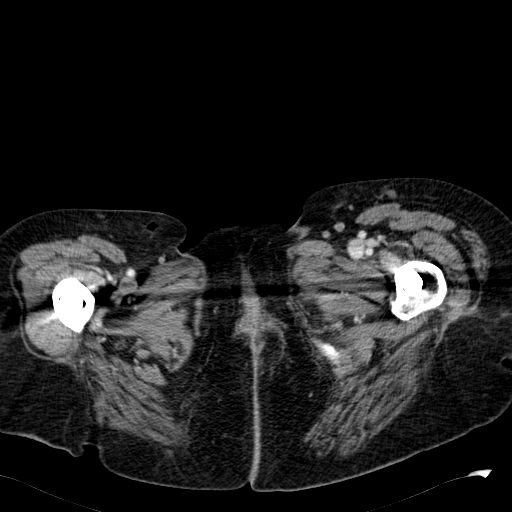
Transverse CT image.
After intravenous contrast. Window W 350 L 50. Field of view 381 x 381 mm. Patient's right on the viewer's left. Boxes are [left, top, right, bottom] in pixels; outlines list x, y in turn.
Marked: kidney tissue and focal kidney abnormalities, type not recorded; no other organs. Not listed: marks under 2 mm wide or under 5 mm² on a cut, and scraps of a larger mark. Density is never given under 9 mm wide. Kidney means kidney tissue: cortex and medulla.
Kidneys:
No kidney is on this slice, which lies about 21 cm below the level of the kidneys.